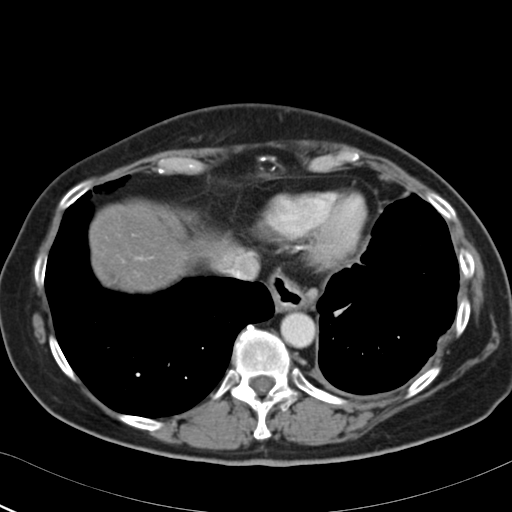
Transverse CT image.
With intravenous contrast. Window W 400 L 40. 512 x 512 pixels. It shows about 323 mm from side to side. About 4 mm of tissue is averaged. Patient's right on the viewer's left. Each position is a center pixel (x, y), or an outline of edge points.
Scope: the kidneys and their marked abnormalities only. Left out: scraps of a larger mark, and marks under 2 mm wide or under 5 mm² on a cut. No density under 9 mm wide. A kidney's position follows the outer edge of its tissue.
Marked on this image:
No kidney is on this slice, which lies roughly 6 cm above the level of the kidneys.